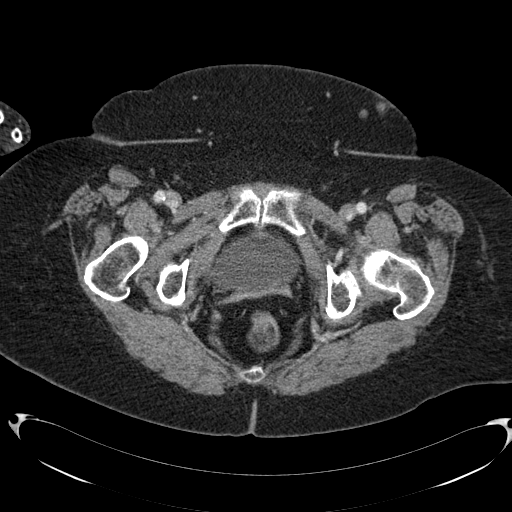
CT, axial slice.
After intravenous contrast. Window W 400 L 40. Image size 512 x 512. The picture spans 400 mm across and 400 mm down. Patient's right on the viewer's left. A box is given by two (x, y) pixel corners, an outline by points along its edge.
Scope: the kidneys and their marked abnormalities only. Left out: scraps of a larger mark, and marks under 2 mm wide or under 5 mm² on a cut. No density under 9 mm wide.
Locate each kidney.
No kidney is on this slice, which lies about 15 cm below the level of the kidneys.
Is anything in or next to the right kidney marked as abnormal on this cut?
No.
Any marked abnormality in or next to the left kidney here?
No.